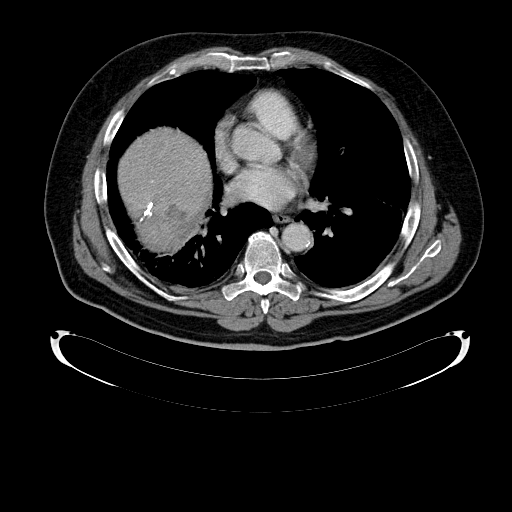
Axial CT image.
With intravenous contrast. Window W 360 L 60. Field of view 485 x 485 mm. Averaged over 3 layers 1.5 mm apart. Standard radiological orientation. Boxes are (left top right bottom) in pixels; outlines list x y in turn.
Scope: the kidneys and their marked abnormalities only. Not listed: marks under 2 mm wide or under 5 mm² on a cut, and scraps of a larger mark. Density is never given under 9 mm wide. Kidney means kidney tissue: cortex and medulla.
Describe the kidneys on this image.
This slice is about 12 cm above the level of the kidneys and shows no kidney.